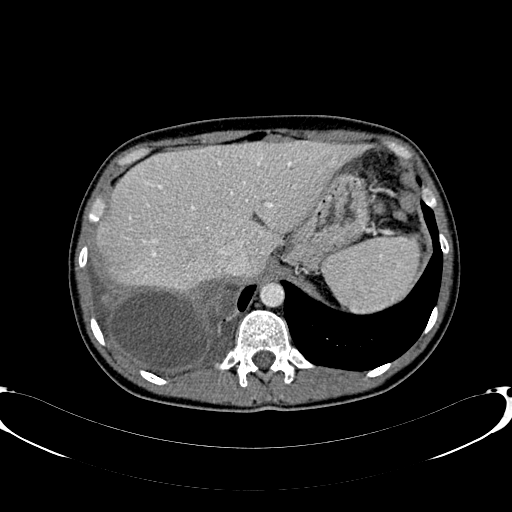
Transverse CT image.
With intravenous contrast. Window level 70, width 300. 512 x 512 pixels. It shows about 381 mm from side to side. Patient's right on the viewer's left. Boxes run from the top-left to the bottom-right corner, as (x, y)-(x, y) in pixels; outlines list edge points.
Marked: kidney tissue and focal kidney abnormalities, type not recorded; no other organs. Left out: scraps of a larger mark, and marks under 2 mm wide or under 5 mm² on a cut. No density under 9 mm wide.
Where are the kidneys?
This slice is less than 3 cm above the level of the kidneys and shows no kidney.
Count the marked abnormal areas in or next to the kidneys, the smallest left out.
None.